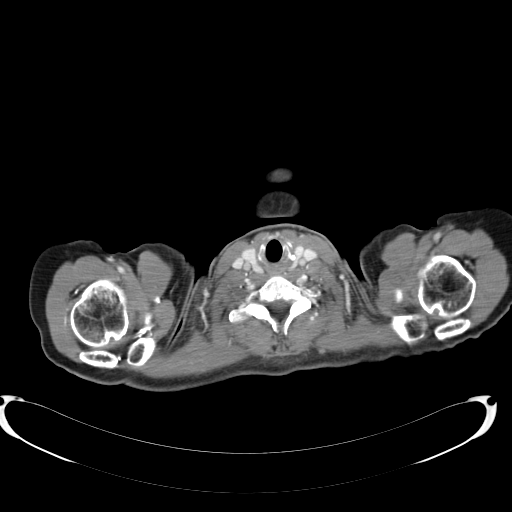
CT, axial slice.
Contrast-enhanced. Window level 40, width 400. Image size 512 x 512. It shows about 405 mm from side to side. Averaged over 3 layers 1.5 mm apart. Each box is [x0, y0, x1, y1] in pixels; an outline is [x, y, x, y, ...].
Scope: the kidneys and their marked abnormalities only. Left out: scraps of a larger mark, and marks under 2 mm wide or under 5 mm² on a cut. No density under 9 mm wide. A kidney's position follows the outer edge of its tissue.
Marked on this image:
No kidney is on this slice, which lies roughly 28 cm above the level of the kidney.